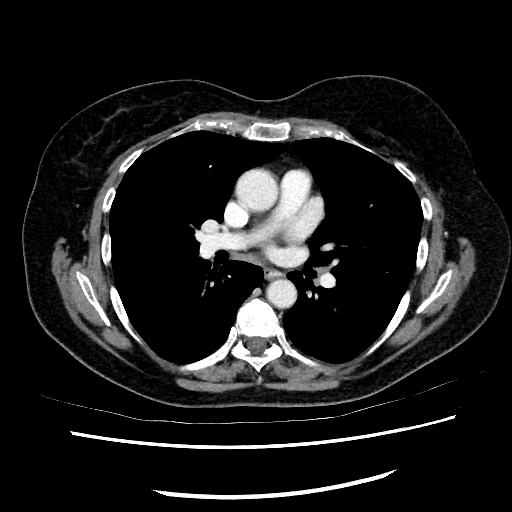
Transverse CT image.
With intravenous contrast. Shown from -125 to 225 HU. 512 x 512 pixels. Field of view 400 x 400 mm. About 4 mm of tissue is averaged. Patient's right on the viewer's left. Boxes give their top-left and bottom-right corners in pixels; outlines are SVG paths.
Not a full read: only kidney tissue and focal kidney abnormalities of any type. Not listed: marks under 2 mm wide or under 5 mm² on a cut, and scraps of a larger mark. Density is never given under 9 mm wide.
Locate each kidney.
This slice is roughly 12 cm above the level of the kidneys and shows no kidney.
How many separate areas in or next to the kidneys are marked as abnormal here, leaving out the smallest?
None.